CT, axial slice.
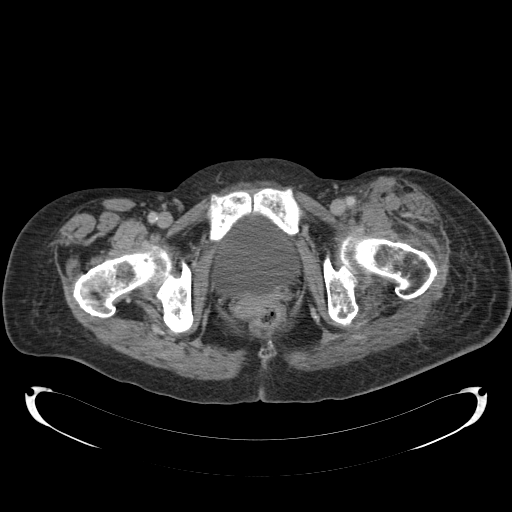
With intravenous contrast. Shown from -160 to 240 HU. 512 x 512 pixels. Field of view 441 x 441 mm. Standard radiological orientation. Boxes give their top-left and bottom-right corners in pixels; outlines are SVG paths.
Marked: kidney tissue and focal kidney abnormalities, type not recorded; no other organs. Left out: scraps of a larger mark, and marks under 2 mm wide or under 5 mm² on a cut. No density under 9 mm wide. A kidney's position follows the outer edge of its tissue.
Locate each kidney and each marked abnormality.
No kidney is on this slice, which lies about 13 cm below the level of the kidneys.